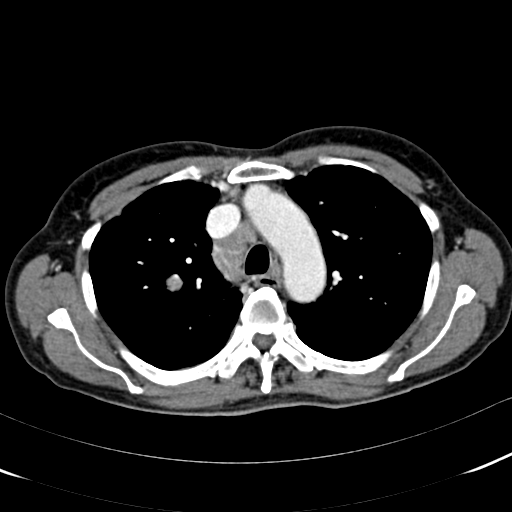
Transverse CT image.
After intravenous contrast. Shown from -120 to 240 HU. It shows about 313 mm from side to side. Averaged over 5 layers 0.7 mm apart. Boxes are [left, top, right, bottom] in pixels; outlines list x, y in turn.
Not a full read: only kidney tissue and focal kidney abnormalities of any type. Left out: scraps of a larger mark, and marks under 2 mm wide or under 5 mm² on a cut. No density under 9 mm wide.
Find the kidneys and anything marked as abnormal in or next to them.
This slice is roughly 16 cm above the level of the kidneys and shows no kidney.